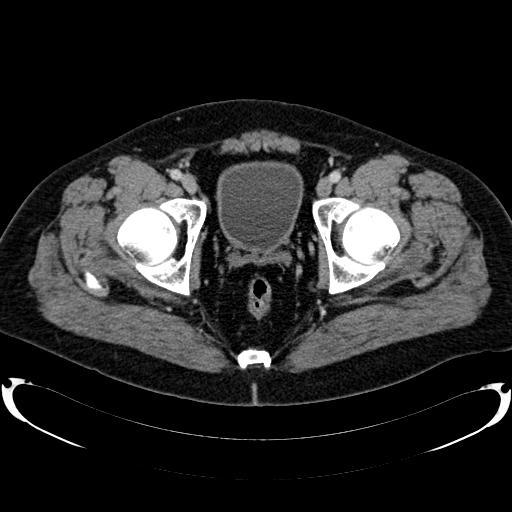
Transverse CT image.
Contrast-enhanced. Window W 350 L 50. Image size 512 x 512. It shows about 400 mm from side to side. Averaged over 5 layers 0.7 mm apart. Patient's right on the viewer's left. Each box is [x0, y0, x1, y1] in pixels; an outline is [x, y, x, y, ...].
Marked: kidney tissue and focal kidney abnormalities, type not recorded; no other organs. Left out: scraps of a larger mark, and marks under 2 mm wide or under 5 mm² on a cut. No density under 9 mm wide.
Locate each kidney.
No kidney is on this slice, which lies roughly 18 cm below the level of the kidneys.
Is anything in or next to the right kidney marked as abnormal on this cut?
No.
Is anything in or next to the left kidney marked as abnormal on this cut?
No.